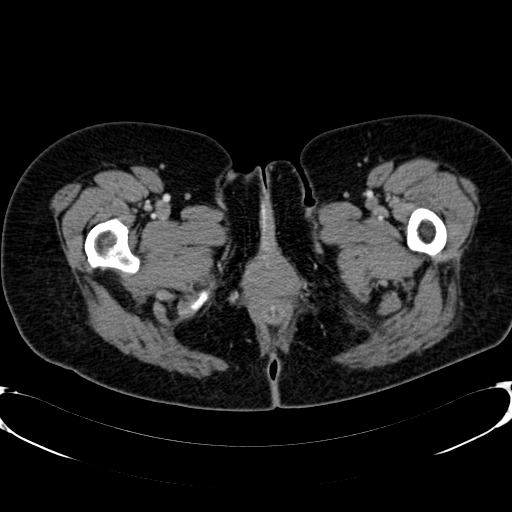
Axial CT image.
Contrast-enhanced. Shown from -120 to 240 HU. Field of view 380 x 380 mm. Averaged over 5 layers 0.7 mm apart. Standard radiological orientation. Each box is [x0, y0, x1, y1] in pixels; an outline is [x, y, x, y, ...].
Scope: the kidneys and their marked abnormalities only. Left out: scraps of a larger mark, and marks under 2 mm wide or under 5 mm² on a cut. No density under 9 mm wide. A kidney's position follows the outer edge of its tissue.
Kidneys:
The slice lies below the level of the kidney, by about 22 cm; no kidney tissue is cut.